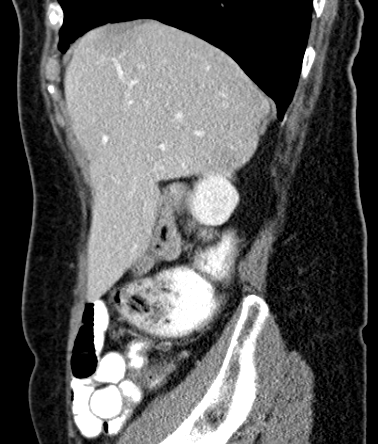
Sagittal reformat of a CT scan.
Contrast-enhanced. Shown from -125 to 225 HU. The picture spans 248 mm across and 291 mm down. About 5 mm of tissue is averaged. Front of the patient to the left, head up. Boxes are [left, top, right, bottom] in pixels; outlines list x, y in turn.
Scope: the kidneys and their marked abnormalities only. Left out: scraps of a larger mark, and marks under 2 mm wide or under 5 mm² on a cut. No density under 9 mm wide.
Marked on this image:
Right kidney [187, 171, 241, 234].
No focal abnormality is marked in the right kidney on this image.